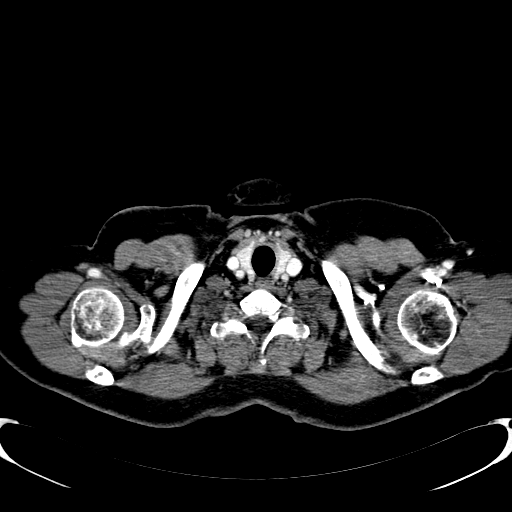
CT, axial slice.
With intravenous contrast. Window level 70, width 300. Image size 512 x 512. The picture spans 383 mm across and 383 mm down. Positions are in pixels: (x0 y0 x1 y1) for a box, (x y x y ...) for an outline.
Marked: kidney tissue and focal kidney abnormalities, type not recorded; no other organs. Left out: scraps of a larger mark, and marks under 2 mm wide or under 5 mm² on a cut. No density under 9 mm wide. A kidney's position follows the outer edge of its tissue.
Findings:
The slice lies above the level of the kidneys, by roughly 27 cm; no kidney tissue is cut.